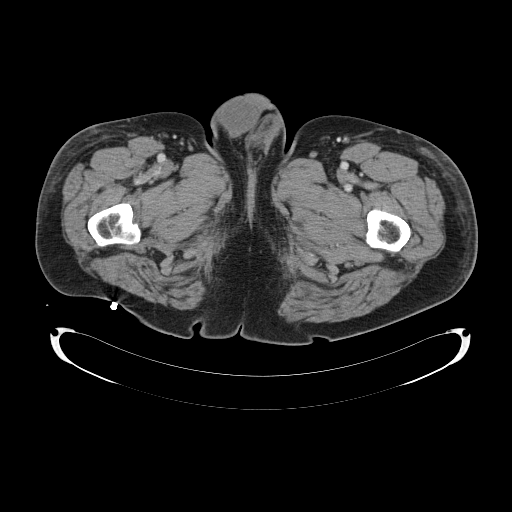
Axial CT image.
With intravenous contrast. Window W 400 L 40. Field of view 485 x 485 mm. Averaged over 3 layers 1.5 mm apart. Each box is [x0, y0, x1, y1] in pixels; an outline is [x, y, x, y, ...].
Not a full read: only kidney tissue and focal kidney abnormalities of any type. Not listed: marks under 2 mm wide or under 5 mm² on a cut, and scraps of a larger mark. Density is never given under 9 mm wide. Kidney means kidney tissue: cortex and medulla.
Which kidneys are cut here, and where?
This slice is roughly 23 cm below the level of the kidneys and shows no kidney.
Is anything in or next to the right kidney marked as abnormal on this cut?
No.
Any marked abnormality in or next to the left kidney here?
No.